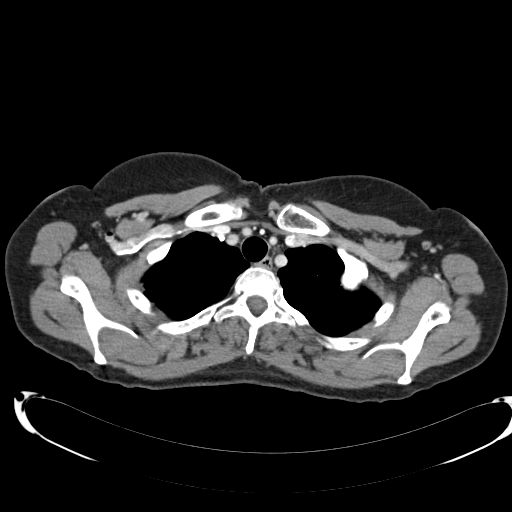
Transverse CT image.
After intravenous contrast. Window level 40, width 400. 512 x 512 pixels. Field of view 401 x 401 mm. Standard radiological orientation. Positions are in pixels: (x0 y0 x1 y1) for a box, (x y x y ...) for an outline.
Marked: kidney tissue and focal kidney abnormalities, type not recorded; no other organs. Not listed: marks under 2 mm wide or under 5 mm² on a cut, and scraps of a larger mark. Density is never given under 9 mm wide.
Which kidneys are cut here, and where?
This slice is about 25 cm above the level of the kidneys and shows no kidney.
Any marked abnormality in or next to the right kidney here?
No.
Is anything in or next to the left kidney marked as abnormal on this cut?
No.